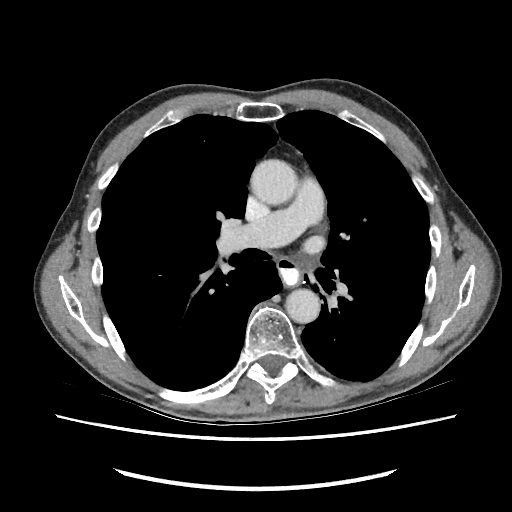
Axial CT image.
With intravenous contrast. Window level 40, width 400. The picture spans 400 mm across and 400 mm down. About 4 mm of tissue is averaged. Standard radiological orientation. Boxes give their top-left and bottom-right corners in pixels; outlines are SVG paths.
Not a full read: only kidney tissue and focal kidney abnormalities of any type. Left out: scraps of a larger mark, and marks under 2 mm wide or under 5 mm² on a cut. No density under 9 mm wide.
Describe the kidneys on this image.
The slice lies above the level of the kidneys, by roughly 14 cm; no kidney tissue is cut.